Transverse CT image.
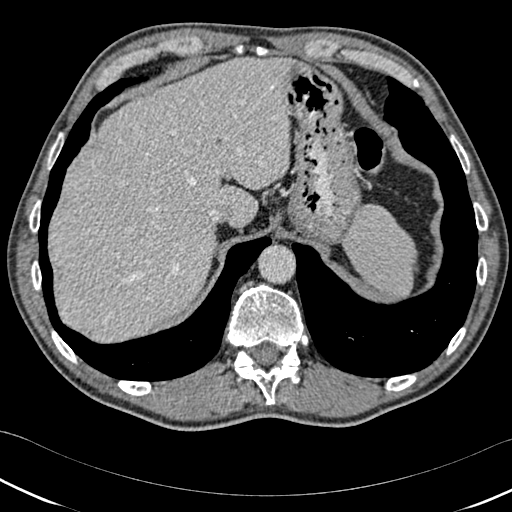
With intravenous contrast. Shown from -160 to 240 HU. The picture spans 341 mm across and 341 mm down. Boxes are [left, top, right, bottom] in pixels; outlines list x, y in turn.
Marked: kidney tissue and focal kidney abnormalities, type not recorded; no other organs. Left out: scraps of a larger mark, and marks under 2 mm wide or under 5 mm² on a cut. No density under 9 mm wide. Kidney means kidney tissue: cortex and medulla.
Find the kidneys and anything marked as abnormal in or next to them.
This slice is less than 3 cm above the level of the kidneys and shows no kidney.